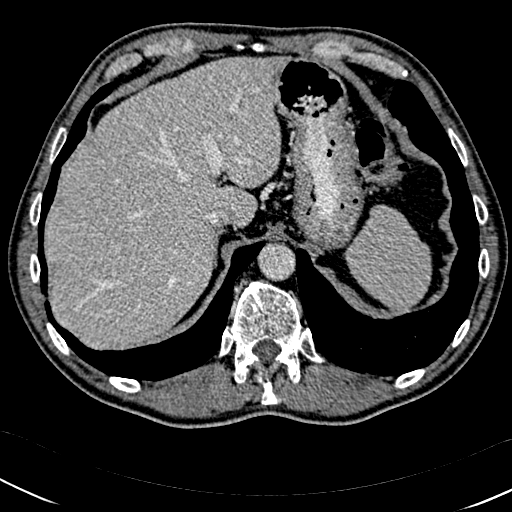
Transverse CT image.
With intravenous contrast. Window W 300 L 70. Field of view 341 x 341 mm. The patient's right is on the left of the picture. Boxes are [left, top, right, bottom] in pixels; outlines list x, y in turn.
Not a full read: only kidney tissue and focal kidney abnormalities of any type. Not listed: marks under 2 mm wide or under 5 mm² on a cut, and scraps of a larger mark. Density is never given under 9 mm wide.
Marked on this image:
No kidney is on this slice, which lies less than 3 cm above the level of the kidneys.